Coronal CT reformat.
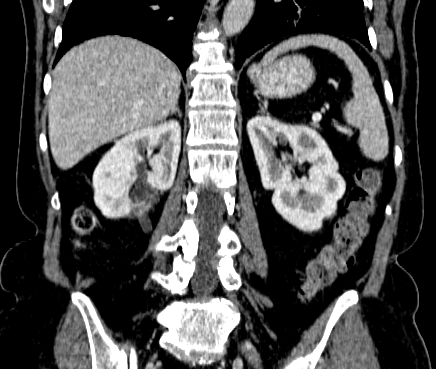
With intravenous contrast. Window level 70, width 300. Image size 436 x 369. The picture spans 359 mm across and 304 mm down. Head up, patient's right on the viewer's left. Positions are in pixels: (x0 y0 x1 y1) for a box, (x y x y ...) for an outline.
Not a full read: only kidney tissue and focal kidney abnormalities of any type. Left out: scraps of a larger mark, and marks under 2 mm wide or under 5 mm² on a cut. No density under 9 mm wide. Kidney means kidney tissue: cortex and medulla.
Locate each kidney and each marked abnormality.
Right kidney tissue: (91 118 183 220). Left kidney (245 113 348 233).
No focal abnormality is marked in either kidney on this image.